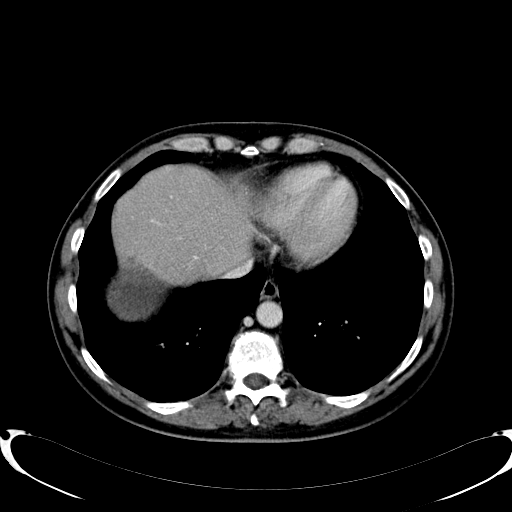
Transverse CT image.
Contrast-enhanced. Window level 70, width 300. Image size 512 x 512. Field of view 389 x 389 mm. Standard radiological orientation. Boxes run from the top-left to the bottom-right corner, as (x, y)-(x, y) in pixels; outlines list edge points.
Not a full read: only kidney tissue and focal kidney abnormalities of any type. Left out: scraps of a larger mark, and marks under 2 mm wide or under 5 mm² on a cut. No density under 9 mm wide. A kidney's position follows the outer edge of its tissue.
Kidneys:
No kidney is on this slice, which lies about 5 cm above the level of the kidneys.